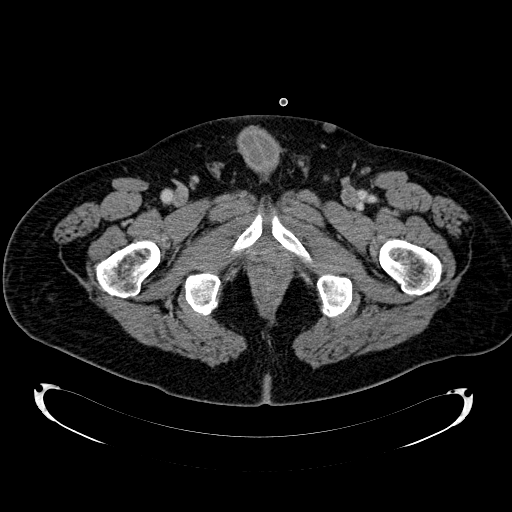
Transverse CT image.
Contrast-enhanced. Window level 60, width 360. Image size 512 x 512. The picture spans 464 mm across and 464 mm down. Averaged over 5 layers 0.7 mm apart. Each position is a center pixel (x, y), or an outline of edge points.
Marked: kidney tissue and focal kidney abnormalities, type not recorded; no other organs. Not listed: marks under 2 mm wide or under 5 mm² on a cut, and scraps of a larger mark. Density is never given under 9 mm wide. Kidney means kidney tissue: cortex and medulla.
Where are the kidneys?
No kidney is on this slice, which lies roughly 23 cm below the level of the kidneys.
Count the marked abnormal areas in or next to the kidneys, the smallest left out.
None.